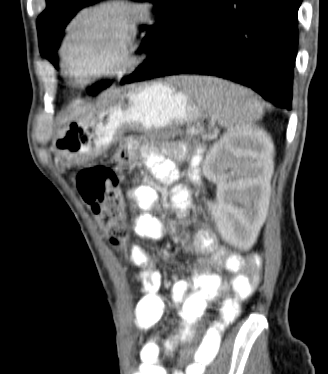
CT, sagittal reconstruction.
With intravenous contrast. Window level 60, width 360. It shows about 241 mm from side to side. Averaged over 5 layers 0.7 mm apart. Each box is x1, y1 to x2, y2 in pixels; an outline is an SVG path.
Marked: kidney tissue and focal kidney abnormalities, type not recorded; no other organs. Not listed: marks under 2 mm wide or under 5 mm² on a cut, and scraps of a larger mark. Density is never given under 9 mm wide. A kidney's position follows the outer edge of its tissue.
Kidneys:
Left kidney tissue: outline M244 126H254L257 128H262L267 131L273 143L275 159V168L272 178L270 205L268 213L258 238L252 248L249 250H240L228 245L217 232L210 213V203L213 201L215 197L216 189L211 181L204 174V170L202 167L206 158L207 151L220 137L232 128Z.
The left kidney shows no marked abnormality here.